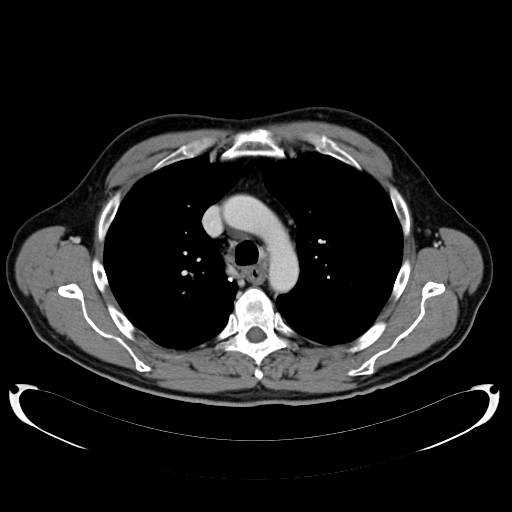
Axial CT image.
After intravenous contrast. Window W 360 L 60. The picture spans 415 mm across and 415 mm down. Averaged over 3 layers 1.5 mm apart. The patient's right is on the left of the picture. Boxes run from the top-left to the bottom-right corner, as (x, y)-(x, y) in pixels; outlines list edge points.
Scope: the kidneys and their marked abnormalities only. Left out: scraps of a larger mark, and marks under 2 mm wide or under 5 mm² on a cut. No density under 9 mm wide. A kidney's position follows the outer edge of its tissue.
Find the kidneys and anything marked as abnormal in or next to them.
No kidney is on this slice, which lies roughly 18 cm above the level of the kidneys.